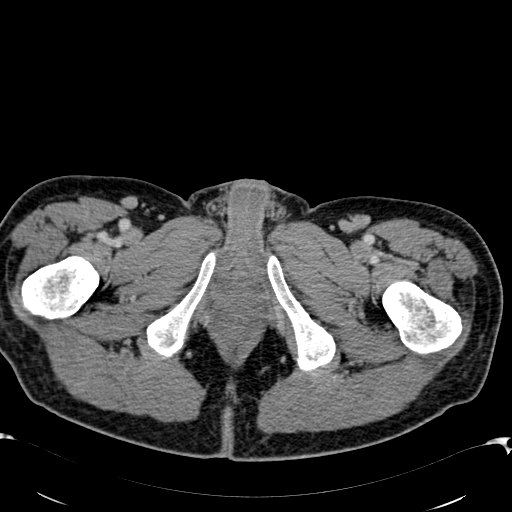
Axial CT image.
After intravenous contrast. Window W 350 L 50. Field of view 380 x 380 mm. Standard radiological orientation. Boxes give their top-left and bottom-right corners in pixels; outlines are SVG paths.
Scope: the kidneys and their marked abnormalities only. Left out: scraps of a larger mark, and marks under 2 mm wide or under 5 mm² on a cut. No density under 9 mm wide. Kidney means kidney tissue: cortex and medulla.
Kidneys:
The slice lies below the level of the kidneys, by roughly 15 cm; no kidney tissue is cut.